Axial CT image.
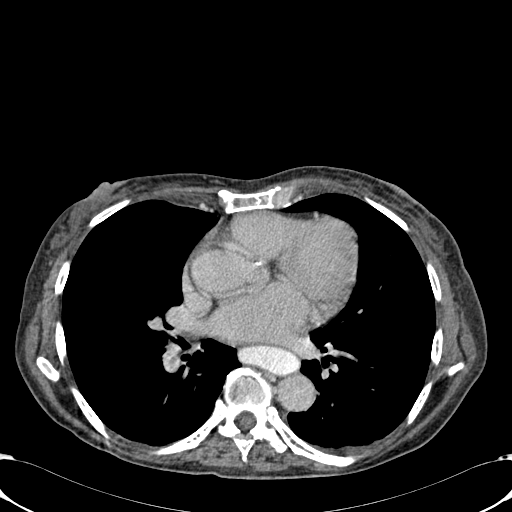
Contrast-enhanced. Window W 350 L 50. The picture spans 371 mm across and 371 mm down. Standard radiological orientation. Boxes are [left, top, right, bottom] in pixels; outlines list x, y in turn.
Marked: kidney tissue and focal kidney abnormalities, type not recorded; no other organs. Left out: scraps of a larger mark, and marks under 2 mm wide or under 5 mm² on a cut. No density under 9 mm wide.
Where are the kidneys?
No kidney is on this slice, which lies about 15 cm above the level of the kidneys.
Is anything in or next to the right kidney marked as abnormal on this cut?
No.
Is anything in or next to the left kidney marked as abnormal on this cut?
No.